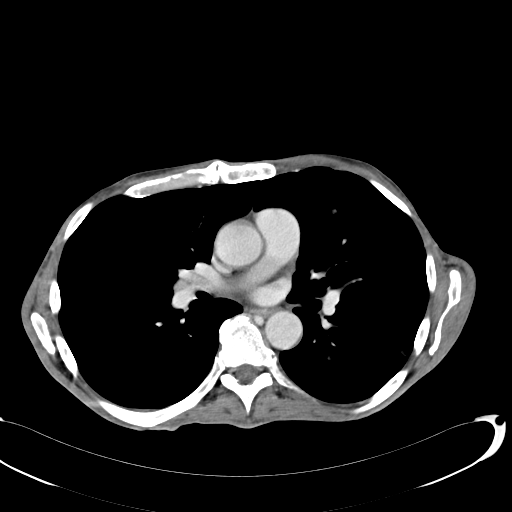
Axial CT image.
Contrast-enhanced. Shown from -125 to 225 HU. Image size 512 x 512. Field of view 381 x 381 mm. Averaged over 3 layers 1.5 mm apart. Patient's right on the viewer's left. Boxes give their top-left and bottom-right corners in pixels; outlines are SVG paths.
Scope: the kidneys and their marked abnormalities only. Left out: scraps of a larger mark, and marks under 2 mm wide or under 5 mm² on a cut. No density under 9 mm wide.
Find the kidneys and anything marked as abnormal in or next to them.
The slice lies above the level of the kidney, by roughly 19 cm; no kidney tissue is cut.